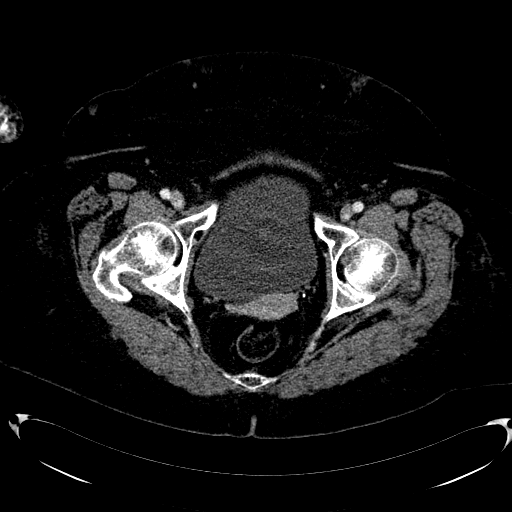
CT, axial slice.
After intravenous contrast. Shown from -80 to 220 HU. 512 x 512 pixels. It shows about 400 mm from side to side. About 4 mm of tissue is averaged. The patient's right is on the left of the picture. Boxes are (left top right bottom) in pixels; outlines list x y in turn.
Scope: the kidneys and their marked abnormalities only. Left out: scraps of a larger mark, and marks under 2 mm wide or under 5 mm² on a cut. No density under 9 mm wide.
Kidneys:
This slice is roughly 13 cm below the level of the kidneys and shows no kidney.